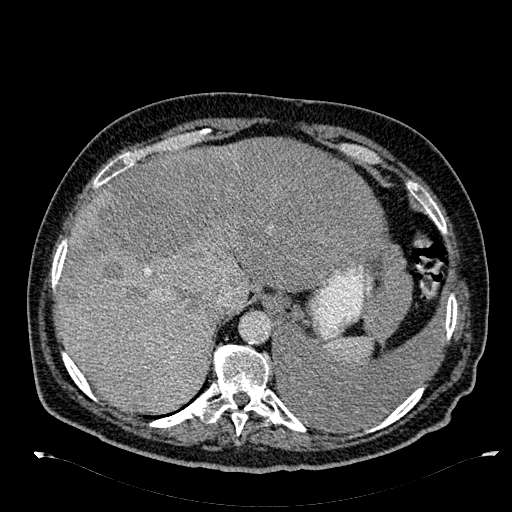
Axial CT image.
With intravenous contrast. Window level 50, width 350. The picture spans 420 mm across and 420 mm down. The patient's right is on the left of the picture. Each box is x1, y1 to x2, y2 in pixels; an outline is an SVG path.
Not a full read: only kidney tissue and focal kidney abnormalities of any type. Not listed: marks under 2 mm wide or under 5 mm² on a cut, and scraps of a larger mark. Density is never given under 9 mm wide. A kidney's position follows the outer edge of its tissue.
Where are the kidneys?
The slice lies above the level of the kidneys, by about 5 cm; no kidney tissue is cut.
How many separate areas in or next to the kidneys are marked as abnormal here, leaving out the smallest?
None.